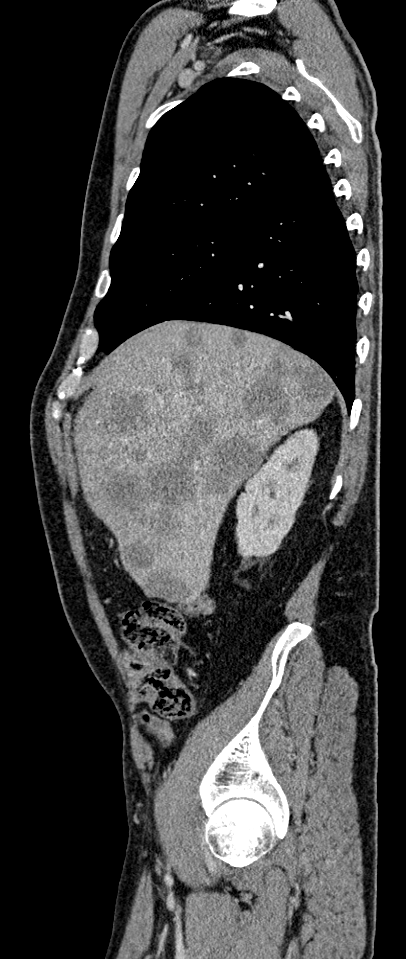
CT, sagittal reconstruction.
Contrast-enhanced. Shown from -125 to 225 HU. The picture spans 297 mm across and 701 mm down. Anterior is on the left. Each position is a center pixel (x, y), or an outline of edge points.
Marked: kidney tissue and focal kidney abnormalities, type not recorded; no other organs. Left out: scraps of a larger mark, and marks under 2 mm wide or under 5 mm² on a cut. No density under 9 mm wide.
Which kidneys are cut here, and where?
Right kidney tissue: outline (304, 429) (311, 429) (316, 434) (318, 438) (318, 448) (317, 454) (313, 461) (311, 475) (308, 481) (308, 487) (305, 490) (303, 502) (298, 507) (296, 514) (294, 516) (292, 527) (283, 539) (278, 549) (272, 554) (267, 557) (253, 557) (251, 559) (245, 559) (238, 552) (237, 536) (235, 534) (235, 528) (237, 525) (237, 501) (240, 495) (245, 490) (245, 486) (248, 480) (258, 472) (260, 468) (267, 462) (275, 449) (283, 444) (293, 434).
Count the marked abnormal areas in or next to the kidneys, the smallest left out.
None.
The right kidney shows no marked focal lesion here.